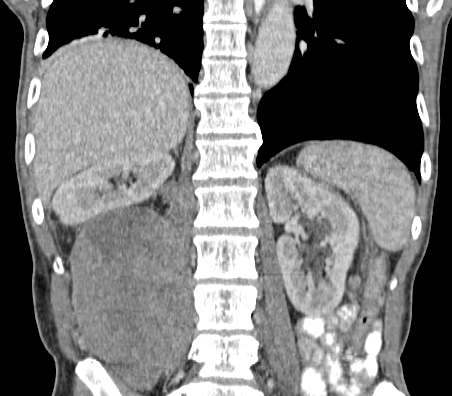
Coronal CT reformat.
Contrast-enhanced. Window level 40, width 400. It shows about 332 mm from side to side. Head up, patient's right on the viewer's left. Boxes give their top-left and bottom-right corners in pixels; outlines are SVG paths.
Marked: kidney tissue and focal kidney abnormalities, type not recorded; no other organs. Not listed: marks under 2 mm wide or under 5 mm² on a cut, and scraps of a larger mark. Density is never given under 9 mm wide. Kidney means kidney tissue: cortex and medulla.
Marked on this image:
The right renal parenchyma is at x1=51 y1=149 x2=177 y2=227. Left kidney x1=263 y1=163 x2=361 y2=319.
No focal abnormality is marked in either kidney on this image.